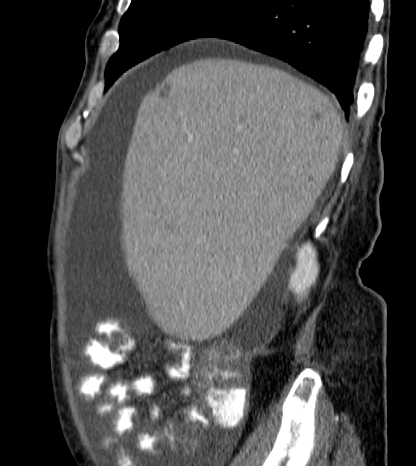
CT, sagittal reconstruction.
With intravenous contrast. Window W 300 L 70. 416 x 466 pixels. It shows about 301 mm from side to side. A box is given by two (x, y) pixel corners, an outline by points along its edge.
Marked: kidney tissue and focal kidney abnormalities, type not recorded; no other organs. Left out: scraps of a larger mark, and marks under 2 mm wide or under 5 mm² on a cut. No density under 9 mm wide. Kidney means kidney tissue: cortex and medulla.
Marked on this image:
Right kidney (287, 242)-(321, 302).
No focal lesion is recorded in the right kidney on this cut.